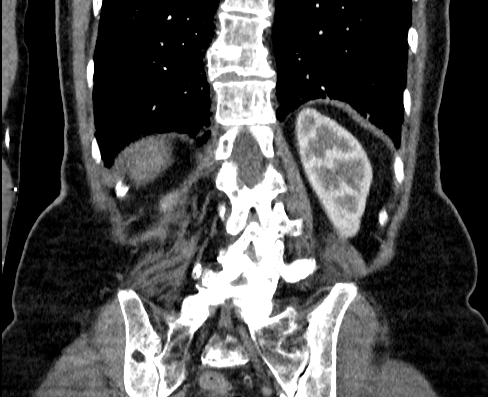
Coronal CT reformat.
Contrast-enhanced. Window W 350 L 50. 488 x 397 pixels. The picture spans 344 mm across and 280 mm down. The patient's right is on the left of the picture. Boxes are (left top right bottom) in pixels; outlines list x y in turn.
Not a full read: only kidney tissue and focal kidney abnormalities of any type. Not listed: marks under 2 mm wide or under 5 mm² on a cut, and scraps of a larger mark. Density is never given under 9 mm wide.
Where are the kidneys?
The right kidney is not seen on this cut. Left kidney tissue: (294 106 374 237).
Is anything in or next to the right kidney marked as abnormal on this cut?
No.
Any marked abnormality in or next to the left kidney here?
No. No focal abnormality is marked in the left kidney on this image.